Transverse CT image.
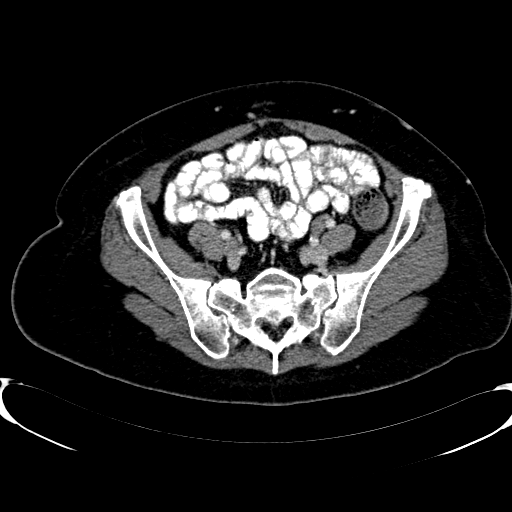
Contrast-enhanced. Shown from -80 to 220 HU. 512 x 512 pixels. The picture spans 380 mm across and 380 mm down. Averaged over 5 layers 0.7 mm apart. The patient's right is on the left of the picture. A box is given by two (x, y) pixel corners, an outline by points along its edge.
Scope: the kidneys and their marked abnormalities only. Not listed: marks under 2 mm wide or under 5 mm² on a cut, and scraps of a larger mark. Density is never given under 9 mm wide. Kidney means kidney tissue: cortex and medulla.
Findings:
The slice lies below the level of the kidneys, by about 8 cm; no kidney tissue is cut.